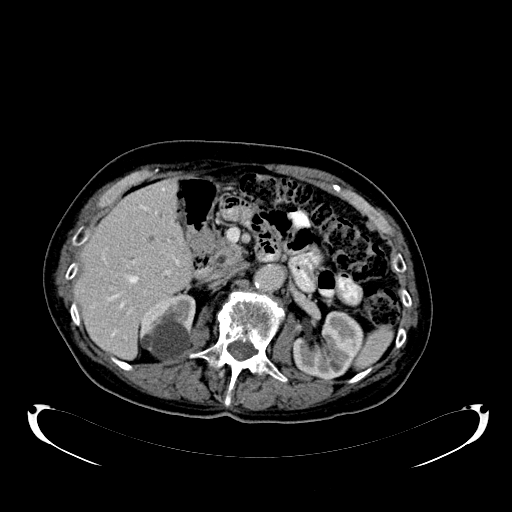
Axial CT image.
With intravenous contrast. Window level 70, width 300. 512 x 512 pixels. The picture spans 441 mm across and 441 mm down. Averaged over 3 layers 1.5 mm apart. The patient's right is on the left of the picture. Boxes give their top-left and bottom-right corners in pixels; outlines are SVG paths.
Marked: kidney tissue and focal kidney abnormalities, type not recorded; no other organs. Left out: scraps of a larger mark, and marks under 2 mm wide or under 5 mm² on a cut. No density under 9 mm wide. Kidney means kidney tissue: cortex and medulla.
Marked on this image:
Right kidney tissue: outline M183 294L192 297L196 305L191 333H188L186 329L176 320L168 318L163 320L160 324H158L152 333L147 334L141 338L142 318L144 313L152 305L165 296H178Z, at the level of its upper pole. Left kidney tissue: outline M332 311L347 313L360 325L363 333V339L359 350L351 363V367L348 369L347 372L341 376L330 379H321L319 377L304 374L296 367L293 353L295 341L296 339L301 338L306 344H308L312 348L315 346L321 348L323 347L326 343L322 336L323 325L326 316Z, at the level of its interpolar region.
[{"finding": "focal abnormality", "kidney": "right", "site": "posterior part", "size": "45 x 38 mm", "density": "attenuation near 10 HU, near water density", "location": "outline M167 318L177 320L186 328L192 336L190 351L186 355L171 362L162 361L152 354L151 347L150 346L149 348H145L142 346L140 341L144 335L151 333L157 324H159L162 320Z"},
{"finding": "focal abnormality", "kidney": "left", "site": "posterior part", "size": "11 x 7 mm", "location": "x1=328 y1=361 x2=342 y2=373"}]